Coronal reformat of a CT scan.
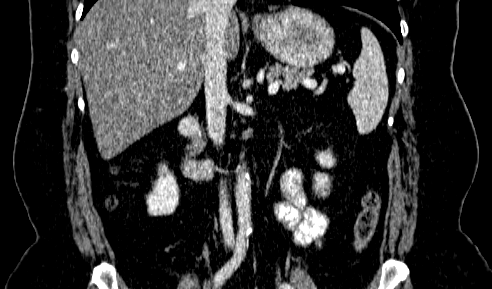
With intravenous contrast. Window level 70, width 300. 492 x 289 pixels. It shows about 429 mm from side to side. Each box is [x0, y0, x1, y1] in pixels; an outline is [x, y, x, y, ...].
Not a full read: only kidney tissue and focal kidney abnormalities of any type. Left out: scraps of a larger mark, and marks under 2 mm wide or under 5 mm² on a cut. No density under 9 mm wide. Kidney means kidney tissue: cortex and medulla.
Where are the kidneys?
The right renal parenchyma is at [148, 174, 179, 217]. Left kidney tissue: in two parts, outline [315, 174, 327, 174, 330, 176, 331, 182, 329, 186, 327, 187, 326, 192, 323, 196, 318, 196, 315, 189, 315, 182, 314, 181] and outline [320, 152, 332, 152, 334, 158, 333, 165, 330, 167, 327, 167, 325, 165, 322, 165, 318, 160, 318, 154].
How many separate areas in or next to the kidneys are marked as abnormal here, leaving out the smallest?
None.
No focal abnormality is recorded in either kidney on this cut.